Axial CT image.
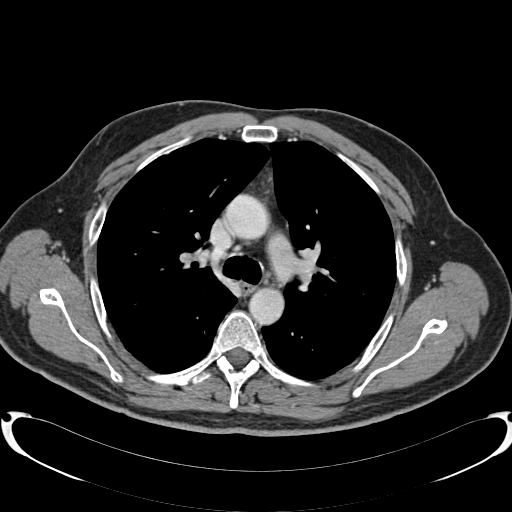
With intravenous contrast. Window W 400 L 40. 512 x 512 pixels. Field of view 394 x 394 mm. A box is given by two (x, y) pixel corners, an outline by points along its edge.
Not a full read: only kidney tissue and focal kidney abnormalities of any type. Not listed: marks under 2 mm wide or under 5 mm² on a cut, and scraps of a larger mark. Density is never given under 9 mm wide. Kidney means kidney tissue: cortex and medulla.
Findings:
No kidney is on this slice, which lies about 17 cm above the level of the kidneys.